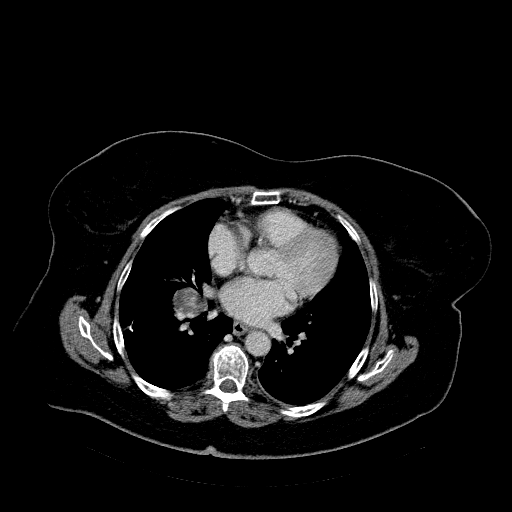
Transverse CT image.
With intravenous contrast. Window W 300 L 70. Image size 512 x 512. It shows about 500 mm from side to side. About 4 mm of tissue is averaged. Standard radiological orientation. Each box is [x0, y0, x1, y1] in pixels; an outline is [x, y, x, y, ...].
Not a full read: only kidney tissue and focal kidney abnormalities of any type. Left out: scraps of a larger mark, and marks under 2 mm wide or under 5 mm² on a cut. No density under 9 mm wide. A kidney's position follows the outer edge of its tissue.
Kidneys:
The slice lies above the level of the kidneys, by roughly 12 cm; no kidney tissue is cut.